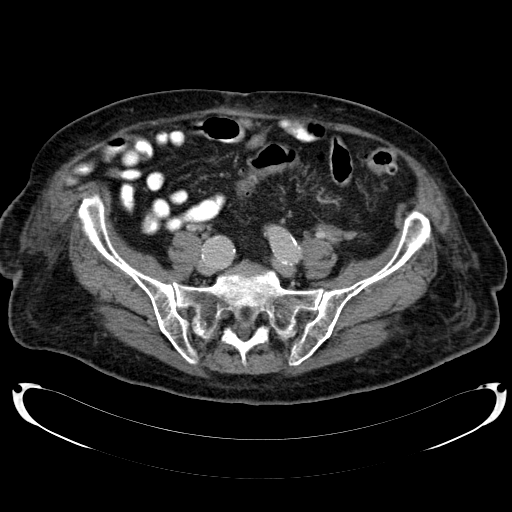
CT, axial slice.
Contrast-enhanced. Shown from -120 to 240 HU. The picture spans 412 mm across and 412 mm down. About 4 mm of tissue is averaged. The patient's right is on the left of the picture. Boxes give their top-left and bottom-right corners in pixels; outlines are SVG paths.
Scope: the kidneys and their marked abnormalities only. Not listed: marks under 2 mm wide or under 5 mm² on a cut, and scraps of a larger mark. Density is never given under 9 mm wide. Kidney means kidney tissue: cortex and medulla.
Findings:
The slice lies below the level of the kidneys, by roughly 6 cm; no kidney tissue is cut.